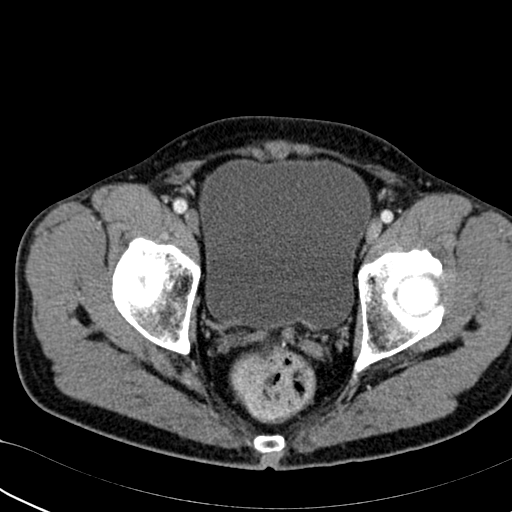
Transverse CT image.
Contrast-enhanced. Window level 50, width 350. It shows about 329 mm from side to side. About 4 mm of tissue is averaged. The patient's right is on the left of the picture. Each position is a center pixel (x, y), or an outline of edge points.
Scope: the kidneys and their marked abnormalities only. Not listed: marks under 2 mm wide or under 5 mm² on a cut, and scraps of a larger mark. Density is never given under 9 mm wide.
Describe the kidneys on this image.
The slice lies below the level of the kidney, by about 16 cm; no kidney tissue is cut.